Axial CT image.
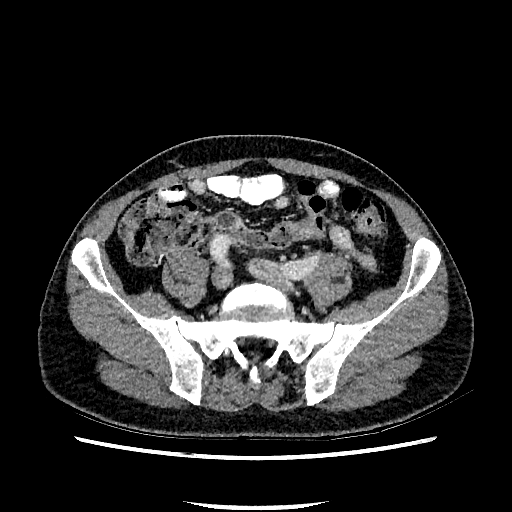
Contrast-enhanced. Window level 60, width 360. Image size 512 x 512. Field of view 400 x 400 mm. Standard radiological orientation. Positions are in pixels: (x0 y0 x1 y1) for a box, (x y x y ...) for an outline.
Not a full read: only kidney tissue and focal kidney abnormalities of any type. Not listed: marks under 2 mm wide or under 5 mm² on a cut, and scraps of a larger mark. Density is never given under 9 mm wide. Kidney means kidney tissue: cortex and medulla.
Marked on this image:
The slice lies below the level of the kidneys, by about 9 cm; no kidney tissue is cut.